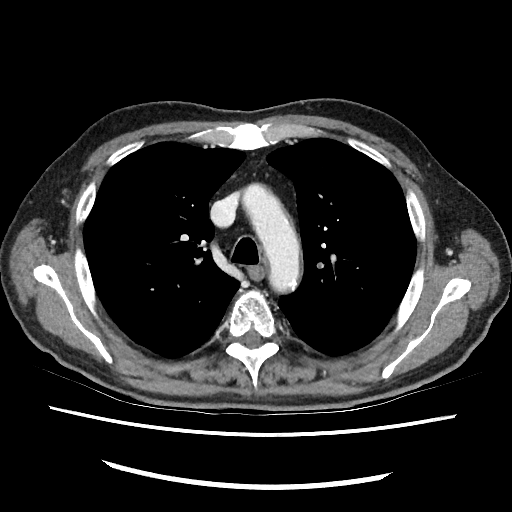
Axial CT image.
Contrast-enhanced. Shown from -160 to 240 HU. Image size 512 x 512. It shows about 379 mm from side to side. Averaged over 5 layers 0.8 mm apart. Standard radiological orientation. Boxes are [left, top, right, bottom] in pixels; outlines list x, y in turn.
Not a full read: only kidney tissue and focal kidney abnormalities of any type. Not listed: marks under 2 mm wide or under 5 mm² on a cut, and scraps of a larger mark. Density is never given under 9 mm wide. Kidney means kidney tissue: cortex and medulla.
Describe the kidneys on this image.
The slice lies above the level of the kidneys, by roughly 20 cm; no kidney tissue is cut.